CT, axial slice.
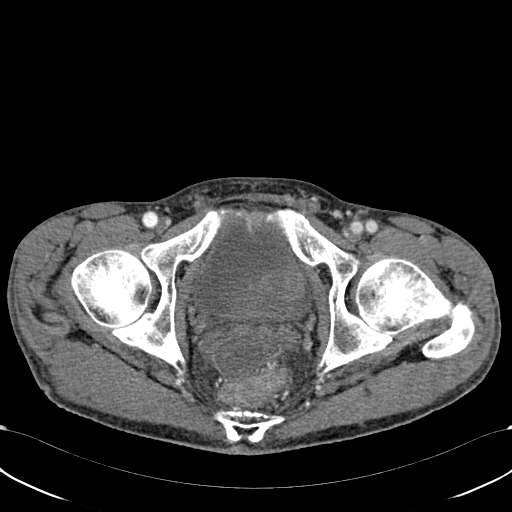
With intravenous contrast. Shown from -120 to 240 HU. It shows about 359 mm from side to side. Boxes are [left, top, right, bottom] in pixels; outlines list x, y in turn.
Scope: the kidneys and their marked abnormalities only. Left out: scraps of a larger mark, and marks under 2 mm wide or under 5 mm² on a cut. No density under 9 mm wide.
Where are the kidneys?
No kidney is on this slice, which lies roughly 16 cm below the level of the kidney.
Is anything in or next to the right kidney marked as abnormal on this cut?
No.
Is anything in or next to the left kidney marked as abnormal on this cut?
No.